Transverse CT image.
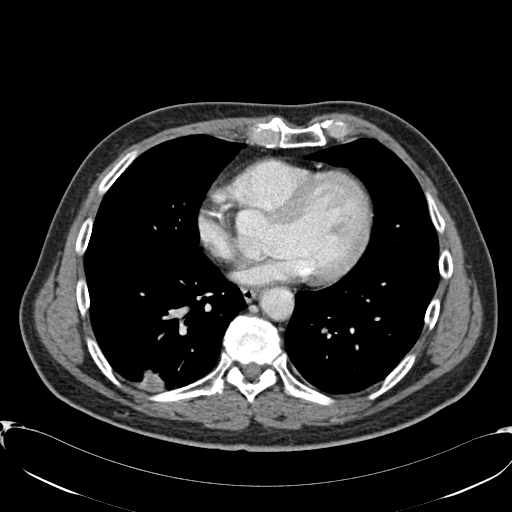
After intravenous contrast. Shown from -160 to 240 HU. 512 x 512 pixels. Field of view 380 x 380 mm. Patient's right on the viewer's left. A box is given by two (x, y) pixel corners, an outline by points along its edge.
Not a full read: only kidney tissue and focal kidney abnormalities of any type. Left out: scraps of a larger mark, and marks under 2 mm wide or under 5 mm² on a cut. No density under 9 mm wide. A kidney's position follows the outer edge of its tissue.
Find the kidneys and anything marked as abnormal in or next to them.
This slice is about 9 cm above the level of the kidney and shows no kidney.